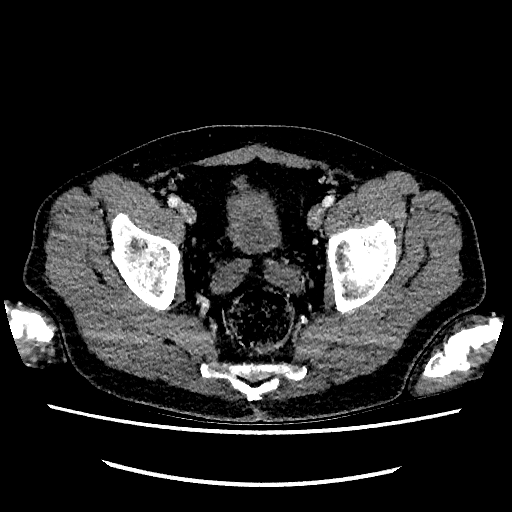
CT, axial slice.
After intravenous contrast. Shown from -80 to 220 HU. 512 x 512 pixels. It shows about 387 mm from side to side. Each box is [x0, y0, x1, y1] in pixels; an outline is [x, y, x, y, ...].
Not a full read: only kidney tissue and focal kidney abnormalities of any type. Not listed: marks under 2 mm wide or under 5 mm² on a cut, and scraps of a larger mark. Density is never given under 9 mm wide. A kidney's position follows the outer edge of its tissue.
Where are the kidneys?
No kidney is on this slice, which lies about 15 cm below the level of the kidney.
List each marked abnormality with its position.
None.